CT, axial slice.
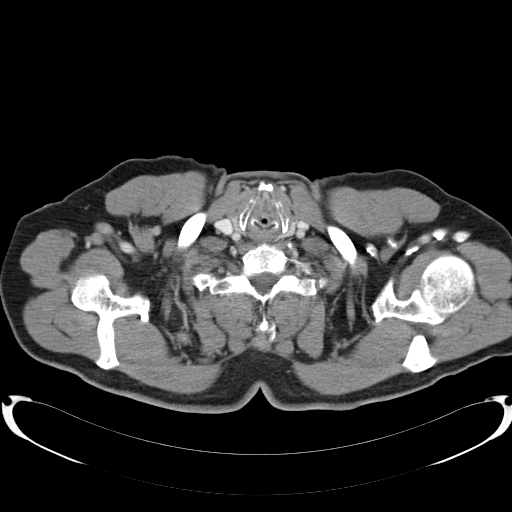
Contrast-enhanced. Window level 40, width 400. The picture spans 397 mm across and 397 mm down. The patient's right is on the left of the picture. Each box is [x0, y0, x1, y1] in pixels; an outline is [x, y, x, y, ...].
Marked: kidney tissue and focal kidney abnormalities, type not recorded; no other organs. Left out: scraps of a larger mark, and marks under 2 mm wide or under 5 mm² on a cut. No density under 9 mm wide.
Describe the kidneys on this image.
No kidney is on this slice, which lies roughly 29 cm above the level of the kidneys.